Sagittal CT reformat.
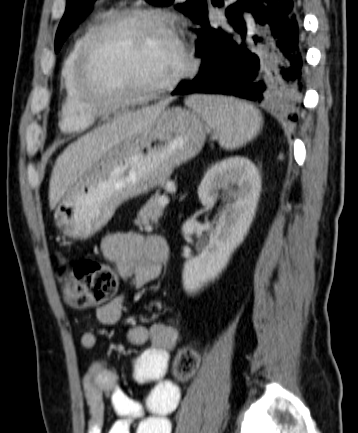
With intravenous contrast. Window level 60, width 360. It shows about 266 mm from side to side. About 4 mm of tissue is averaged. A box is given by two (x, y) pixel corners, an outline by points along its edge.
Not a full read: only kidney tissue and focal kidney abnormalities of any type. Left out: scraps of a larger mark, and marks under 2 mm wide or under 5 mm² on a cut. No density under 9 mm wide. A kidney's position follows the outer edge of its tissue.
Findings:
Left kidney tissue: outline (237, 155) (250, 159) (259, 168) (261, 188) (255, 215) (246, 236) (231, 256) (229, 262) (222, 273) (215, 280) (210, 282) (198, 292) (190, 294) (185, 290) (183, 284) (183, 270) (185, 262) (188, 258) (195, 258) (203, 249) (208, 242) (209, 236) (215, 227) (216, 220) (219, 215) (226, 209) (229, 202) (229, 201) (226, 199) (227, 195) (224, 192) (221, 192) (218, 195) (214, 206) (210, 209) (206, 209) (200, 202) (198, 189) (205, 172) (214, 163) (217, 163) (223, 159).
No focal abnormality is marked in the left kidney on this image.